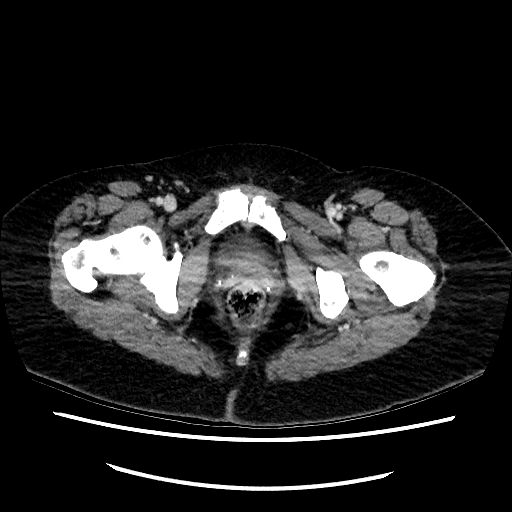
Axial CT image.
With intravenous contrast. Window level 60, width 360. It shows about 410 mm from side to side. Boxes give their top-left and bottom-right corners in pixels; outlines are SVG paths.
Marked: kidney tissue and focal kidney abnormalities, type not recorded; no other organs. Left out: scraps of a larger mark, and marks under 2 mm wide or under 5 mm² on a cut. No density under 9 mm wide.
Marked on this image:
The slice lies below the level of the kidneys, by about 15 cm; no kidney tissue is cut.